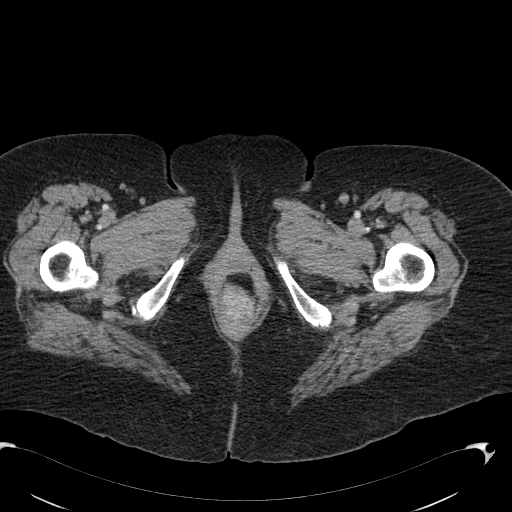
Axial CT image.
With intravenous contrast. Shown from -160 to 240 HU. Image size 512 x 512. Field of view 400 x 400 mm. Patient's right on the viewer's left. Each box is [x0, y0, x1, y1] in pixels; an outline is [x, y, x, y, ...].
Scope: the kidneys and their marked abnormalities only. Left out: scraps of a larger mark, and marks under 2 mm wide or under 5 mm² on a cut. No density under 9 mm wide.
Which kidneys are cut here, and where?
No kidney is on this slice, which lies about 24 cm below the level of the kidneys.
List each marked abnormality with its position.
None.